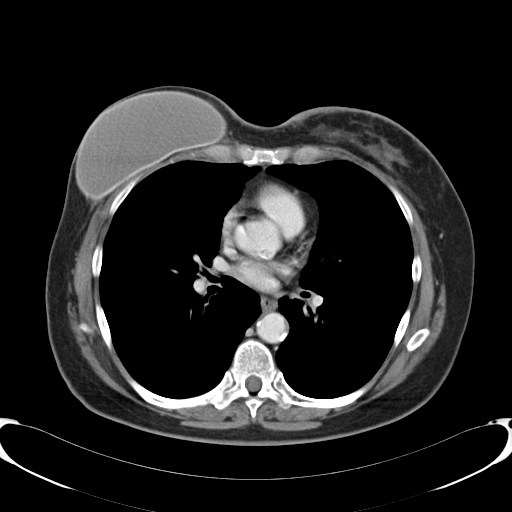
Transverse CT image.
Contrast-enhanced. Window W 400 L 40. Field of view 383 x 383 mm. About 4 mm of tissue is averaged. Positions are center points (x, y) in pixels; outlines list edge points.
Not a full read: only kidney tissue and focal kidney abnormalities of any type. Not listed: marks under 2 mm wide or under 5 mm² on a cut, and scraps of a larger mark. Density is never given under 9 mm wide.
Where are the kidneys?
This slice is roughly 13 cm above the level of the kidneys and shows no kidney.
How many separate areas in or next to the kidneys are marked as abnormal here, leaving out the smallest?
None.